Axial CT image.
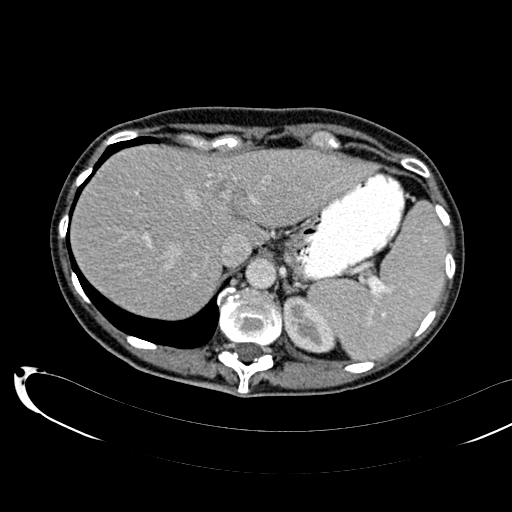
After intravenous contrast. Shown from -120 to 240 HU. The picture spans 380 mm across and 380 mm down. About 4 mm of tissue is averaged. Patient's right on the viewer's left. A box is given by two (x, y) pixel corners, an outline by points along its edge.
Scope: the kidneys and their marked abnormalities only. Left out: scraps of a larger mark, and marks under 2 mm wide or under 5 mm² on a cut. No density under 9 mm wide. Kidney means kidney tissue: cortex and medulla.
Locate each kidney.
The right kidney is not seen on this cut. The left renal parenchyma is at (282, 294)-(339, 355); the slice crosses its upper third.
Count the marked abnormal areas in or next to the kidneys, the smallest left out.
None.
No lesion is recorded in the left kidney on this cut.